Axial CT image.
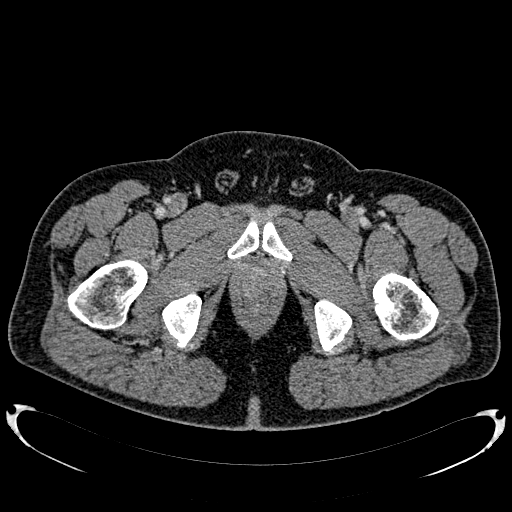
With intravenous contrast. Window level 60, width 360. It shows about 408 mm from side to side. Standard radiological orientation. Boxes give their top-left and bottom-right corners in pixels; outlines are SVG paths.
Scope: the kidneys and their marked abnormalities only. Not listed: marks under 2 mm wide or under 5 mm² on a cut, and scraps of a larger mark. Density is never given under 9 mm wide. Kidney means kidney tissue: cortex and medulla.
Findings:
No kidney is on this slice, which lies about 18 cm below the level of the kidneys.